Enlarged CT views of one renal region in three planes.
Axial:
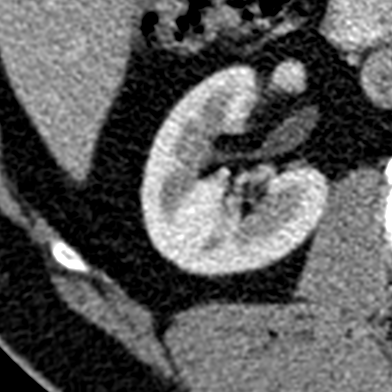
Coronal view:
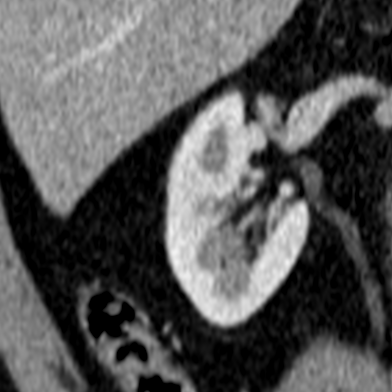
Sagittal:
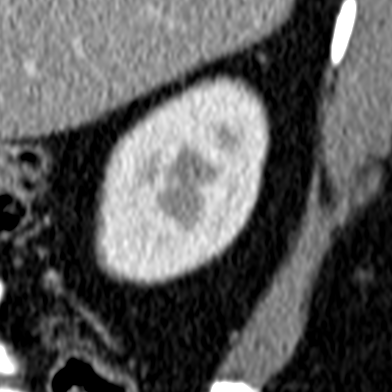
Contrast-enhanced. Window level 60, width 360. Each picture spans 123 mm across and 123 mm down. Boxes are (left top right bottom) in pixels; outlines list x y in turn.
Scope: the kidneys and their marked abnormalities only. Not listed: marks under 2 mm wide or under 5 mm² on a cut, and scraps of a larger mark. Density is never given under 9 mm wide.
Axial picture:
Right kidney tissue: (138 62 332 278), at the level of its interpolar region.
The right kidney shows no marked lesion here.
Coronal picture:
The right renal parenchyma is at (162 87 312 331).
No focal abnormality is marked in the right kidney on this image.
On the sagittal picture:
Right kidney (95 73 272 287).
No focal abnormality is marked in the right kidney on this image.